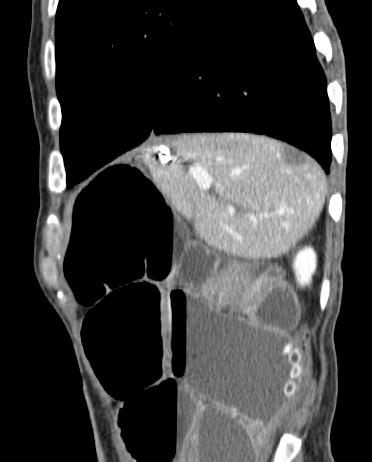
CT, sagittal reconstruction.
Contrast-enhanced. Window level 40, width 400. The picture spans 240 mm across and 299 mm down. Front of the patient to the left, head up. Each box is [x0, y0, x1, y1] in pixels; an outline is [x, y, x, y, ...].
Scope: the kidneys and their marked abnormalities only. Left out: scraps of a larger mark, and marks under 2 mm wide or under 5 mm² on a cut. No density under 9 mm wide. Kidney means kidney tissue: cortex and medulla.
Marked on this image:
Right kidney tissue: outline [307, 248, 310, 248, 313, 251, 317, 260, 315, 263, 313, 273, 311, 275, 311, 278, 309, 280, 309, 282, 308, 283, 301, 283, 300, 280, 297, 278, 297, 271, 294, 268, 294, 258, 301, 251, 303, 251].
No focal abnormality is marked in the right kidney on this image.